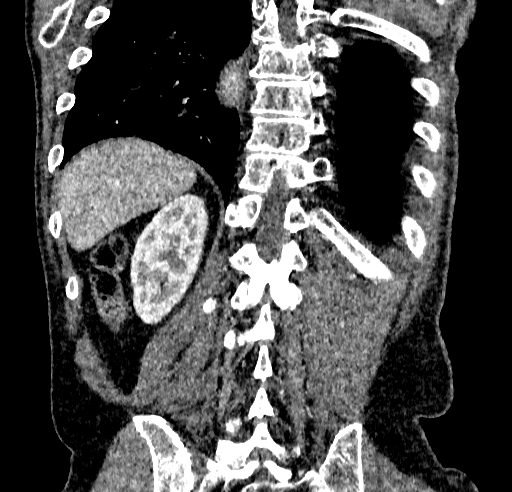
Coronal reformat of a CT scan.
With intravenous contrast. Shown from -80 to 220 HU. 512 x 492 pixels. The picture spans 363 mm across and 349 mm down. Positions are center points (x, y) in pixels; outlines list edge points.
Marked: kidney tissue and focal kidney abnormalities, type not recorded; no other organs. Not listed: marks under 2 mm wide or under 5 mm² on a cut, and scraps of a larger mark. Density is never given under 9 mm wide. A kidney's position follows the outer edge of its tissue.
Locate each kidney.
Right kidney tissue: outline (188, 194) (190, 196) (195, 196) (201, 199) (206, 210) (207, 227) (205, 238) (203, 240) (202, 256) (197, 267) (197, 270) (188, 288) (176, 305) (159, 322) (155, 324) (146, 323) (138, 314) (132, 297) (132, 282) (130, 269) (135, 245) (145, 227) (150, 223) (159, 210) (174, 199) (185, 196). No left kidney on this image.
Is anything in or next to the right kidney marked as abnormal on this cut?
Yes. 8 mm lesion of the right kidney, at center (143, 279). Lesion of the right kidney, at center (161, 280); only its edge is cut here.
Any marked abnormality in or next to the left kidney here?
No.